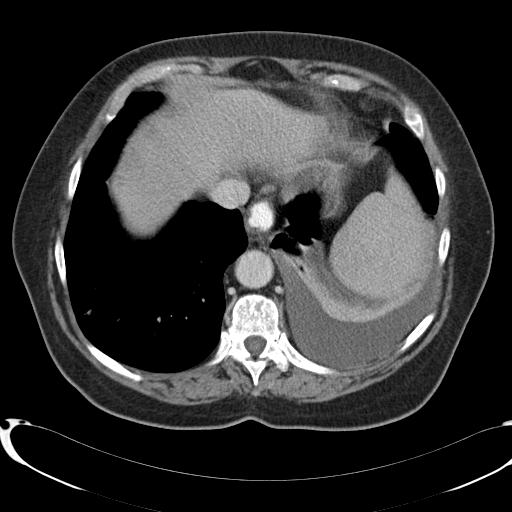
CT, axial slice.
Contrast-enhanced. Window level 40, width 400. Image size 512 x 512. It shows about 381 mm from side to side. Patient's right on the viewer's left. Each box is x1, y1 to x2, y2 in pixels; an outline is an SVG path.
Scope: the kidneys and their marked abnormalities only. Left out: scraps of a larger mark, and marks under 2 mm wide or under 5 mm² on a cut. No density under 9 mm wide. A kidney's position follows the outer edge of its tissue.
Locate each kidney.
The slice lies above the level of the kidneys, by about 4 cm; no kidney tissue is cut.
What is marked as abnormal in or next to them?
None.